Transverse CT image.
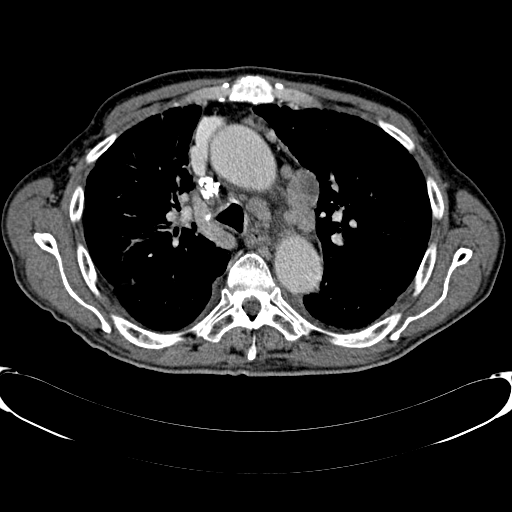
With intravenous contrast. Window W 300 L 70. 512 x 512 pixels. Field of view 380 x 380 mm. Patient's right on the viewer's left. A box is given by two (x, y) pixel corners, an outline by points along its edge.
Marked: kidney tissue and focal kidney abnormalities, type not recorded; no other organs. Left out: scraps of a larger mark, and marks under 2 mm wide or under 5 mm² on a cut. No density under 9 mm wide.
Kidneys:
The slice lies above the level of the kidneys, by roughly 18 cm; no kidney tissue is cut.